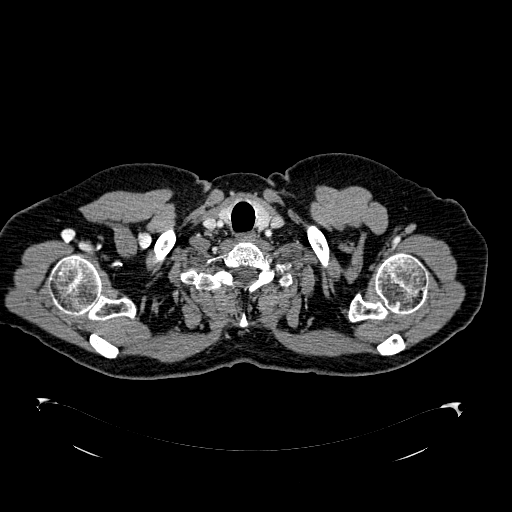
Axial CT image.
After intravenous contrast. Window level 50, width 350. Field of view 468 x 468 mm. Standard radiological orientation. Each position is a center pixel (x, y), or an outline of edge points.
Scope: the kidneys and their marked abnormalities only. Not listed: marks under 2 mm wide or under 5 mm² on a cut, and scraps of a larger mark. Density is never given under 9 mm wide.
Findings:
This slice is about 27 cm above the level of the kidneys and shows no kidney.